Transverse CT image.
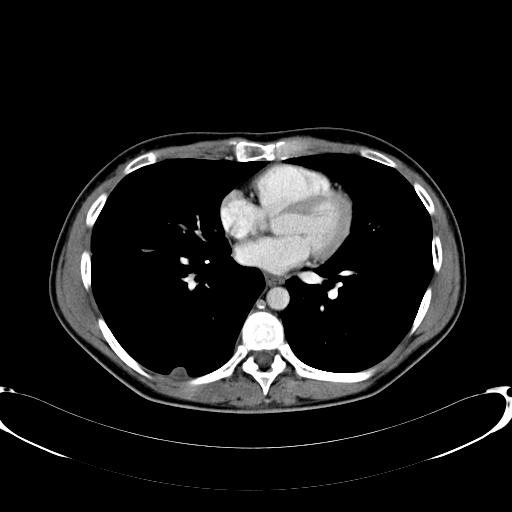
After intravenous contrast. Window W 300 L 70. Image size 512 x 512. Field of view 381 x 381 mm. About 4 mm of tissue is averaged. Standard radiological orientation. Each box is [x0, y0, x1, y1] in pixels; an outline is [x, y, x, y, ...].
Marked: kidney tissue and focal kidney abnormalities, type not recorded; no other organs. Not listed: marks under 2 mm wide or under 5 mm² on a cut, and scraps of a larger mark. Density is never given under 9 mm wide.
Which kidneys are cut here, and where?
The slice lies above the level of the kidneys, by roughly 10 cm; no kidney tissue is cut.
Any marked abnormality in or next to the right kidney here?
No.
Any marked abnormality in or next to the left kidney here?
No.